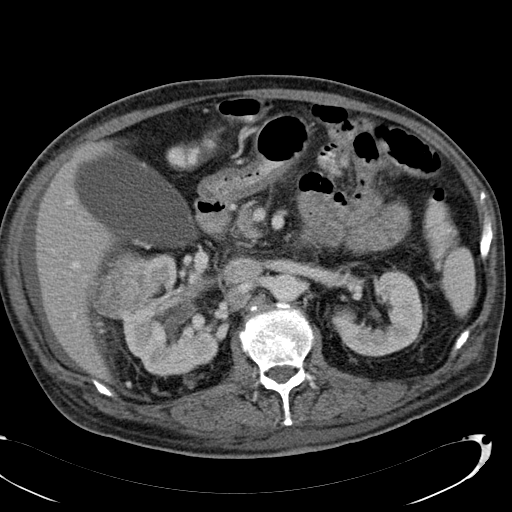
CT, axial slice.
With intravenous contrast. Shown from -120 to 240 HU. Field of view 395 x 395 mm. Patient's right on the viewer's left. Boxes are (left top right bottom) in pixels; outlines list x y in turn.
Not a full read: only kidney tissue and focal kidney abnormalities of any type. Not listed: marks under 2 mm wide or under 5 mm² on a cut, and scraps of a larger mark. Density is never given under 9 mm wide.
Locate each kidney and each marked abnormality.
Right kidney tissue: outline (166 254 174 258 176 267 175 283 172 286 163 285 158 292 153 295 153 297 157 299 165 297 165 302 159 305 162 307 167 307 162 315 159 315 157 317 157 319 165 329 166 344 168 346 178 346 181 343 186 343 189 338 199 337 202 333 210 333 218 342 218 351 209 363 201 364 200 366 195 367 192 371 185 373 184 375 161 376 154 375 153 373 149 372 145 368 143 362 137 356 134 355 130 348 128 347 126 335 124 334 123 321 133 318 139 314 147 301 152 276 152 272 146 263 147 259 155 258 158 255). The left renal parenchyma is at (330 269 425 358).
- The right kidney has an abnormality of 55 by 41 mm, anterolateral part, outline (132 255 145 259 152 271 150 291 143 310 136 317 126 321 108 318 98 314 93 308 91 300 93 286 95 283 100 281 110 272 116 259 120 256); about 70 HU inside.
No abnormality is recorded in the left kidney on this cut.